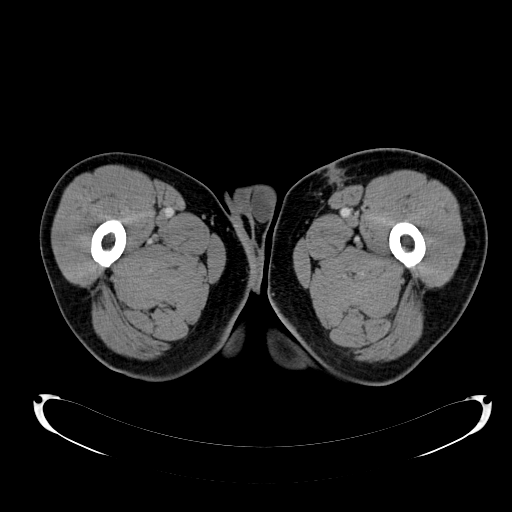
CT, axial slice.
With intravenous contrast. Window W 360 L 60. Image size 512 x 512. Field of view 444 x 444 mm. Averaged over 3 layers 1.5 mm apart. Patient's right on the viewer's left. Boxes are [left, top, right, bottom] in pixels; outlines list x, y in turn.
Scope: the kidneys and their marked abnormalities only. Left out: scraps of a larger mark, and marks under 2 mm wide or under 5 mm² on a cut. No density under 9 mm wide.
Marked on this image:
This slice is about 29 cm below the level of the kidneys and shows no kidney.